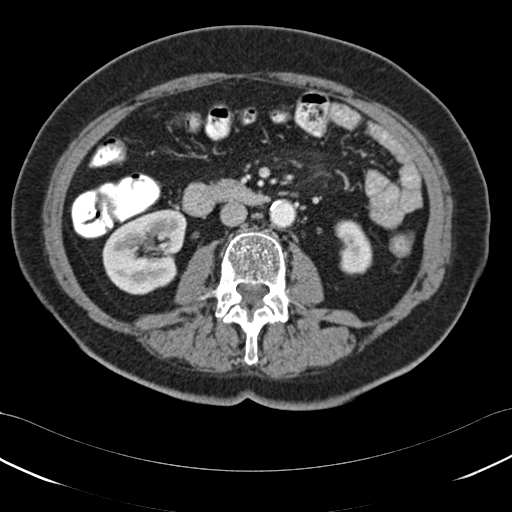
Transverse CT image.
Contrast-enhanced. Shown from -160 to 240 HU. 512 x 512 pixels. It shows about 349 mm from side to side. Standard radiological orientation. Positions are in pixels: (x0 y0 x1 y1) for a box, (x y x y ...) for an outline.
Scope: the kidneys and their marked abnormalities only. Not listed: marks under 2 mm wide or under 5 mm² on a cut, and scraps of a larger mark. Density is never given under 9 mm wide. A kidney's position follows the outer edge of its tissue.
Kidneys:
Right kidney tissue: outline (161 210 178 211 185 217 185 221 187 222 187 228 185 230 183 237 183 244 180 247 179 251 176 254 172 255 173 262 175 263 176 267 176 274 175 277 167 285 161 286 160 288 152 290 151 292 145 293 144 295 134 295 133 293 128 292 127 290 120 289 110 279 109 275 107 274 106 267 104 266 103 247 106 245 110 236 120 227 124 226 125 224 134 222 137 218 143 217 144 215). Left kidney tissue: outline (342 220 351 220 352 222 359 224 362 231 367 236 368 241 370 242 371 264 370 267 367 270 363 271 362 273 349 274 343 271 342 267 340 266 340 261 342 260 340 252 343 248 343 243 342 240 337 236 336 224 341 222).
No focal abnormality is marked in the left kidney on this image.